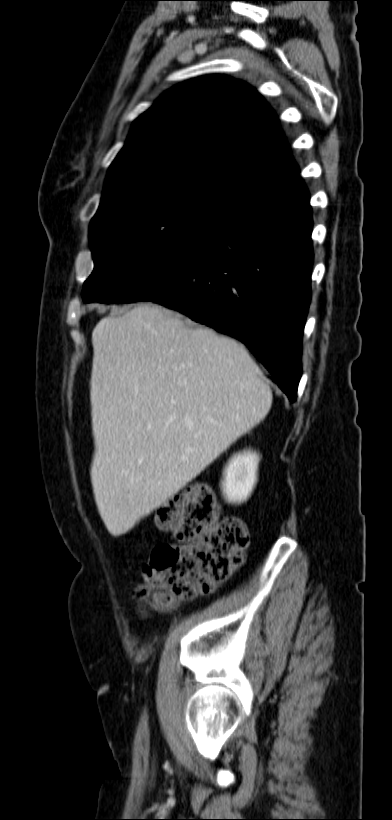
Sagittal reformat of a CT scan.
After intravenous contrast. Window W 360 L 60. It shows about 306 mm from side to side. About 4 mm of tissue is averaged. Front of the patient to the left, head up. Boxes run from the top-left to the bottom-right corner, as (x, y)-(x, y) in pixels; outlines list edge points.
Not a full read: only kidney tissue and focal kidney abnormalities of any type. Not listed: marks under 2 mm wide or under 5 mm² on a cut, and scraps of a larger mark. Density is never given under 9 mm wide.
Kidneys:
The right renal parenchyma is at (218, 447)-(261, 505).
No focal lesion is recorded in the right kidney on this cut.